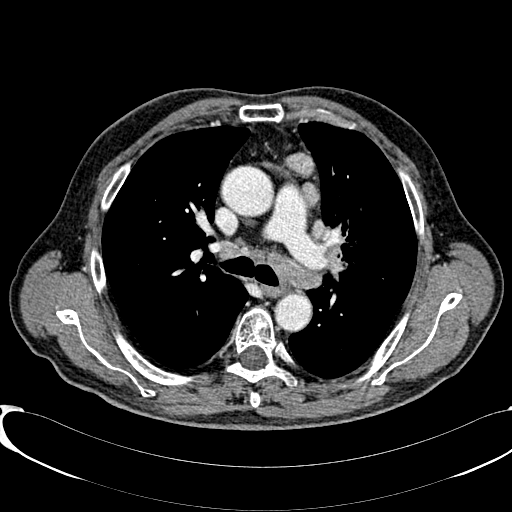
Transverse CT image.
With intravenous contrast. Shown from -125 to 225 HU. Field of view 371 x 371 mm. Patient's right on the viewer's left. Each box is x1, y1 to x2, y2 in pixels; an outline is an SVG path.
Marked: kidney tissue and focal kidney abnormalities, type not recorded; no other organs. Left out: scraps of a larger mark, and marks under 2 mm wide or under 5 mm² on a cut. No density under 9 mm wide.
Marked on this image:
No kidney is on this slice, which lies roughly 16 cm above the level of the kidneys.